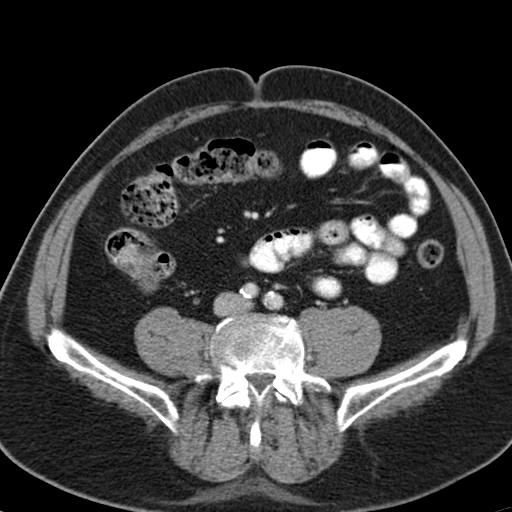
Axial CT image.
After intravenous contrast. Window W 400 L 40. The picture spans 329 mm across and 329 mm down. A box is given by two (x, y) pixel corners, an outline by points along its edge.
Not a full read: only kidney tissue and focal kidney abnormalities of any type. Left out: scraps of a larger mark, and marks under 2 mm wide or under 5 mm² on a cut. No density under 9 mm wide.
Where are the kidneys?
This slice is less than 3 cm below the level of the kidneys and shows no kidney.
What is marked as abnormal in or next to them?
None.